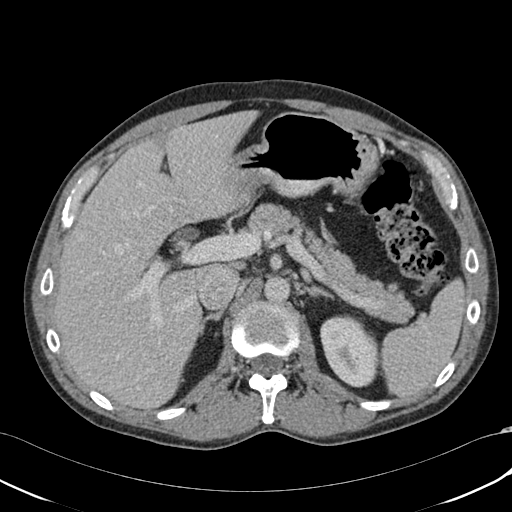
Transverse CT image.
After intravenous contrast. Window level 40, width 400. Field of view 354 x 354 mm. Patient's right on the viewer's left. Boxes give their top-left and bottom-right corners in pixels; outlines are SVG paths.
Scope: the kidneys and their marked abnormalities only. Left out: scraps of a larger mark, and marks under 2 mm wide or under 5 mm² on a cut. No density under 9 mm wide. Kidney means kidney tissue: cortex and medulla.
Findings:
The right kidney is not seen on this cut. Left kidney x1=319 y1=317 x2=379 y2=389; the slice crosses its upper pole.
No focal abnormality is recorded in the left kidney on this cut.